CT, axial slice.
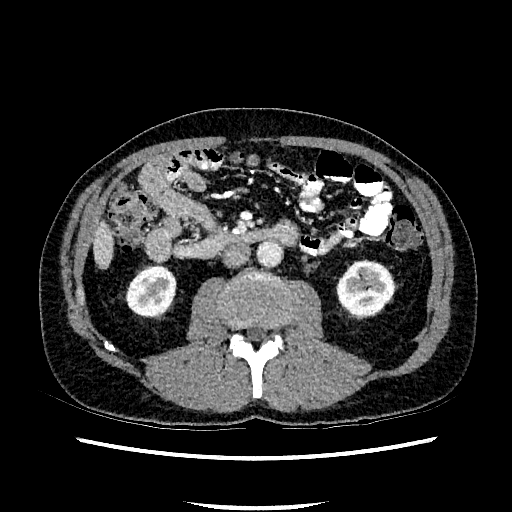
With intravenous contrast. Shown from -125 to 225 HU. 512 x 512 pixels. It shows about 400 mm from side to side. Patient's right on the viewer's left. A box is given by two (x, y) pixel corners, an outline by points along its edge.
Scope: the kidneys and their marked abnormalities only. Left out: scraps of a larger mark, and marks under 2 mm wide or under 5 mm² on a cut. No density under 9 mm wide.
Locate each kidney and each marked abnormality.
Right kidney (125, 264)-(177, 318), at the level of its lower pole. The left renal parenchyma is at (336, 258)-(396, 318), at the level of its lower pole.
No abnormality is recorded in either kidney on this cut.